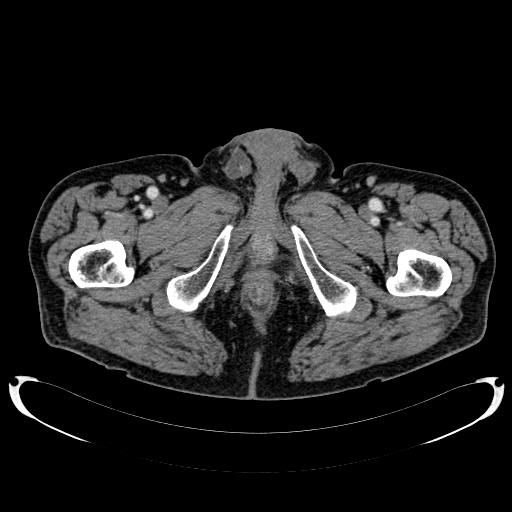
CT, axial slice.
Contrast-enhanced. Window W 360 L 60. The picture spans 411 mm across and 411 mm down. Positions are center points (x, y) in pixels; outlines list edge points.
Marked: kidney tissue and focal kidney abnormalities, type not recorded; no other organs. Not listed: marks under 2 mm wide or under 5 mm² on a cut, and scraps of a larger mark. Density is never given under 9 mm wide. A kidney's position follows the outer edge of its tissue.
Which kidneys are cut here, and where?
This slice is about 21 cm below the level of the kidneys and shows no kidney.
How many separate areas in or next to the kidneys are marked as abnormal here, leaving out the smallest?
None.